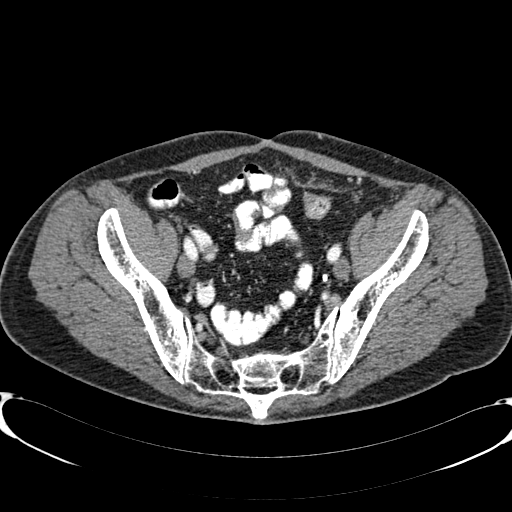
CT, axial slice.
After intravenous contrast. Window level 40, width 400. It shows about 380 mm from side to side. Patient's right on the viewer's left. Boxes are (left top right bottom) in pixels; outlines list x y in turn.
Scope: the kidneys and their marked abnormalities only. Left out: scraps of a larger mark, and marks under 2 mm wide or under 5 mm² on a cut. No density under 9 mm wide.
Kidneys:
This slice is about 13 cm below the level of the kidneys and shows no kidney.